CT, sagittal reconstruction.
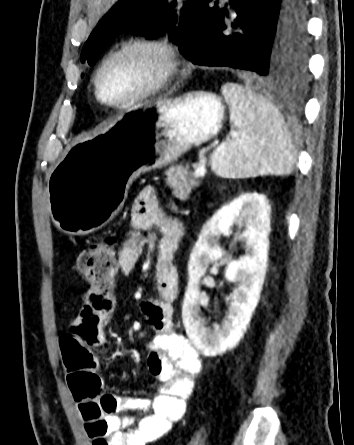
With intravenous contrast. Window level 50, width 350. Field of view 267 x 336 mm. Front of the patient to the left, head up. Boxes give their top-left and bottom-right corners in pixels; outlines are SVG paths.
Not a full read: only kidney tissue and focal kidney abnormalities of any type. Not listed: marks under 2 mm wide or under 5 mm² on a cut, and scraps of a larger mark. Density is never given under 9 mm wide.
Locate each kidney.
The left renal parenchyma is at x1=180 y1=190 x2=272 y2=359.
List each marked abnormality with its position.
No focal abnormality is marked in the left kidney on this image.